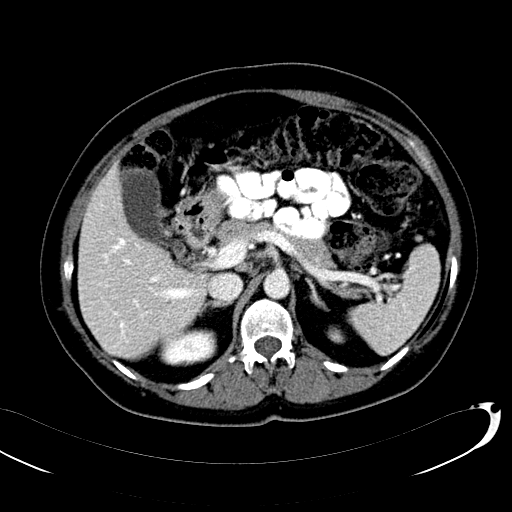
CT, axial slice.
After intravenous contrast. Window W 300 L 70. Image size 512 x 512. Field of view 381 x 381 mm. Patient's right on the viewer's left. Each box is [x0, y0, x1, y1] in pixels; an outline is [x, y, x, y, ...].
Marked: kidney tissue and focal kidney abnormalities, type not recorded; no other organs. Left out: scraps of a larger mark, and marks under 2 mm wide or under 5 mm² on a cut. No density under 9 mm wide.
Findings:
Right kidney [159, 330, 218, 366]; the slice crosses its upper third. The left renal parenchyma is at [326, 325, 346, 345].
No focal abnormality is marked in either kidney on this image.